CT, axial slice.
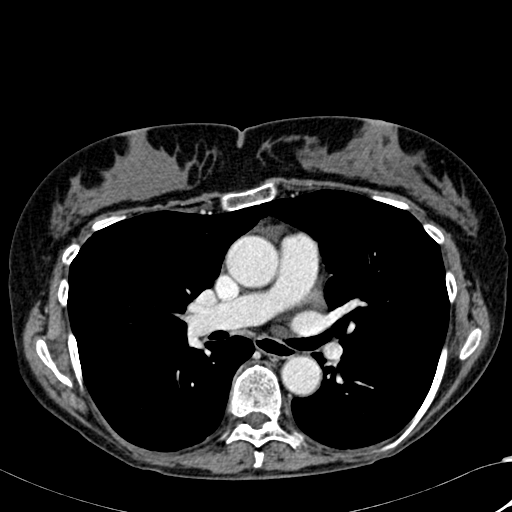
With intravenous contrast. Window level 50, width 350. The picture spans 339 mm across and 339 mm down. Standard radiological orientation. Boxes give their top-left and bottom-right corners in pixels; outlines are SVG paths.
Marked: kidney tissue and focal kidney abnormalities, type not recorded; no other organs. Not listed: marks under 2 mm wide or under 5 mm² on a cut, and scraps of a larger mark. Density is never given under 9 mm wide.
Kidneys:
This slice is about 14 cm above the level of the kidney and shows no kidney.